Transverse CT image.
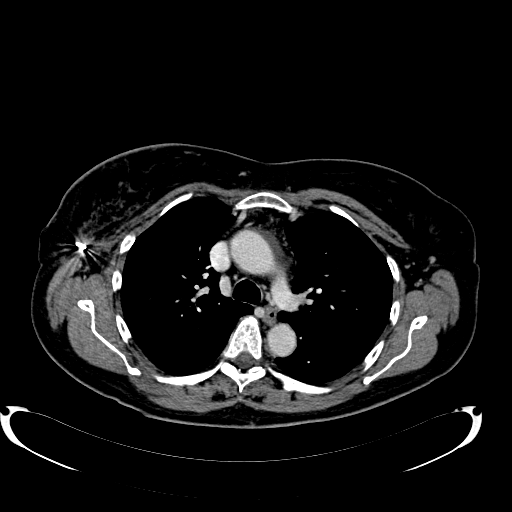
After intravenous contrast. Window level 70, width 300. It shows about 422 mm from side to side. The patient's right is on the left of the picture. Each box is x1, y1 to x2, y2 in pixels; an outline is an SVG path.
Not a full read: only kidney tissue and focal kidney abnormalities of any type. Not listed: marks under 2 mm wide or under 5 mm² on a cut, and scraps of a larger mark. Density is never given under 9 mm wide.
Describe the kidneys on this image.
This slice is about 15 cm above the level of the kidneys and shows no kidney.